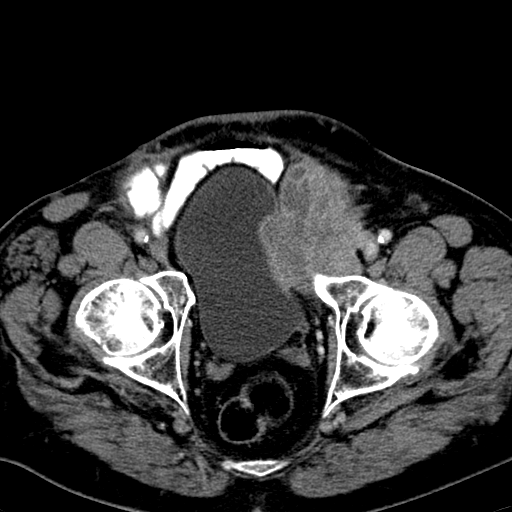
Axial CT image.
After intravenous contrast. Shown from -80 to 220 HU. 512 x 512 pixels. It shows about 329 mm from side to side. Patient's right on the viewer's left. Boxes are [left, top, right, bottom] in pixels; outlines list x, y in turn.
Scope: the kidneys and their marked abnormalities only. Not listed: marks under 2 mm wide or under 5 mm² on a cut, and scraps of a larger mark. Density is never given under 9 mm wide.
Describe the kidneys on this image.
This slice is roughly 15 cm below the level of the kidneys and shows no kidney.